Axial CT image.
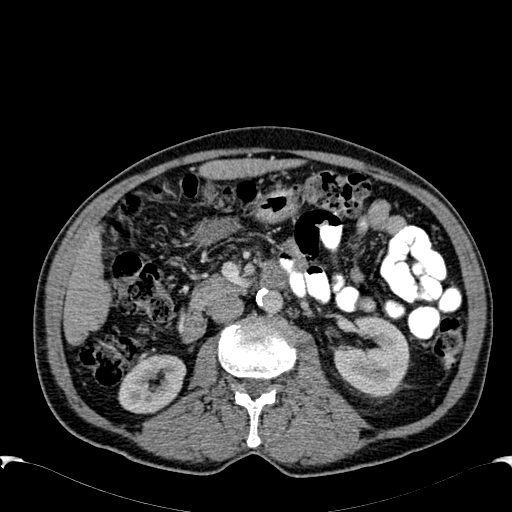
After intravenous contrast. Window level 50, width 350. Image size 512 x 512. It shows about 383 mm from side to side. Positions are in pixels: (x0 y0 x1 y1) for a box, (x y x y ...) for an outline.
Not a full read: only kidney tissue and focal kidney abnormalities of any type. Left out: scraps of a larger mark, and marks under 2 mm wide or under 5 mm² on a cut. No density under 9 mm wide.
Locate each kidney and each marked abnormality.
Right kidney (117 354 188 416), cut through its lower third. Left kidney (334 315 411 396); the slice crosses its middle third.
No abnormality is recorded in either kidney on this cut.